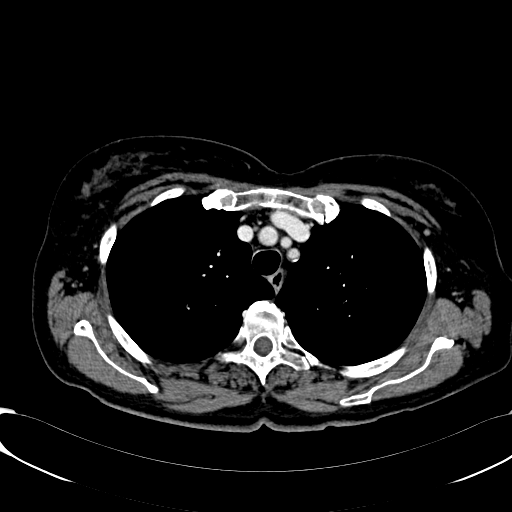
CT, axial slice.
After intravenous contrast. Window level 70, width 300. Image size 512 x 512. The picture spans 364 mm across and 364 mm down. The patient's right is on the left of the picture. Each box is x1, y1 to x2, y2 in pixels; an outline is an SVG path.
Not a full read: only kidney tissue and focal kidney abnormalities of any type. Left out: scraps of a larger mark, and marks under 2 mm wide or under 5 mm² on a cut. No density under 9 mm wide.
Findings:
This slice is about 23 cm above the level of the kidneys and shows no kidney.